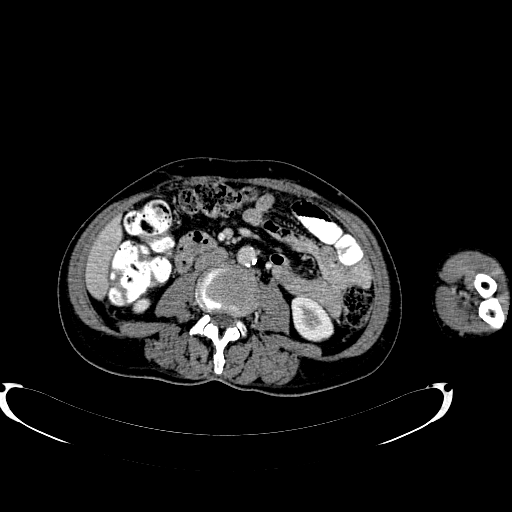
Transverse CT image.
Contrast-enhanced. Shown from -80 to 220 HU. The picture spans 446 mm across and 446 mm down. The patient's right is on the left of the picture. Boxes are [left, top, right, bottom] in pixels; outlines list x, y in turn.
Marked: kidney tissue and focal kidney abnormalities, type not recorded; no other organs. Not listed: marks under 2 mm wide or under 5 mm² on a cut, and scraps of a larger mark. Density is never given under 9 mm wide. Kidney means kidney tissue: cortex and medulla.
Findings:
Right kidney tissue: outline [143, 297, 148, 298, 151, 301, 151, 306, 146, 312, 136, 315, 132, 312, 132, 304, 135, 300], at the level of its lower pole. Left kidney tissue: outline [296, 297, 311, 298, 323, 307, 333, 324, 332, 335, 325, 340, 316, 342, 309, 341, 298, 333, 293, 320, 292, 311, 292, 300], at the level of its lower pole.
No abnormality is recorded in the right kidney on this cut.